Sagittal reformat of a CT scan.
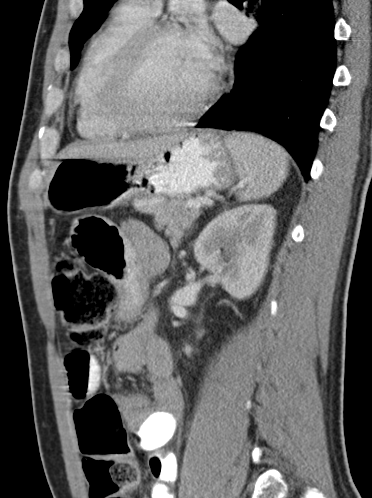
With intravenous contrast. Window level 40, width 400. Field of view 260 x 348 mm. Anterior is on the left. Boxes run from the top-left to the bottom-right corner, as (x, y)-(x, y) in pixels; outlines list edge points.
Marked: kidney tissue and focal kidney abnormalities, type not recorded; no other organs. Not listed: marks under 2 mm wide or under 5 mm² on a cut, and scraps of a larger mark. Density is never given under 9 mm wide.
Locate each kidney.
Left kidney tissue: outline (254, 204) (267, 204) (275, 210) (275, 229) (272, 240) (272, 247) (269, 254) (268, 267) (265, 276) (259, 288) (250, 297) (239, 300) (229, 295) (218, 282) (217, 276) (214, 273) (211, 271) (207, 271) (197, 262) (195, 257) (194, 245) (196, 239) (206, 225) (223, 211) (234, 207).
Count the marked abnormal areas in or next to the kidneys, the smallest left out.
None.
No focal abnormality is marked in the left kidney on this image.